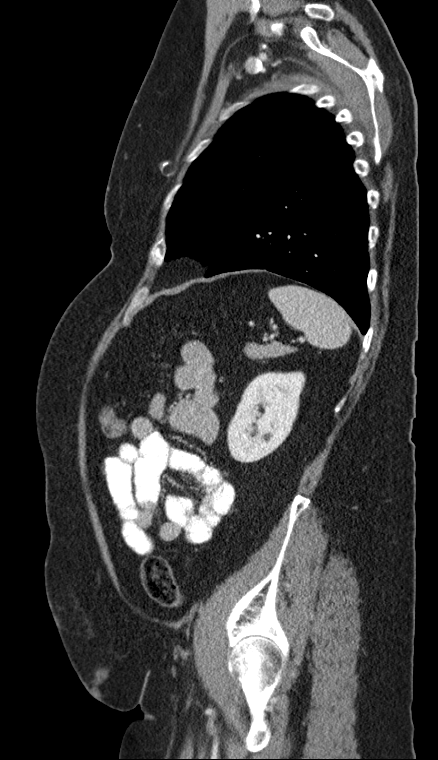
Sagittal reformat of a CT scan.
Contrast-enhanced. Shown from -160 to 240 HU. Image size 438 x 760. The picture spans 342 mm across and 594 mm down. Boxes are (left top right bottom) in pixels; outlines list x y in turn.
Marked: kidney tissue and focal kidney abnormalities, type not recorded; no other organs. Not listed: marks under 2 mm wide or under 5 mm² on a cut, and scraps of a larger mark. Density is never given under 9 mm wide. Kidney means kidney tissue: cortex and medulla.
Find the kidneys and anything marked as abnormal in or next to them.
The left renal parenchyma is at (226 370 307 465).
| Finding and side | Description | Size on this cut | Attenuation | Position |
|---|---|---|---|---|
| lesion, left kidney | lower pole | 7 x 6 mm | - | (262 432 272 442) |